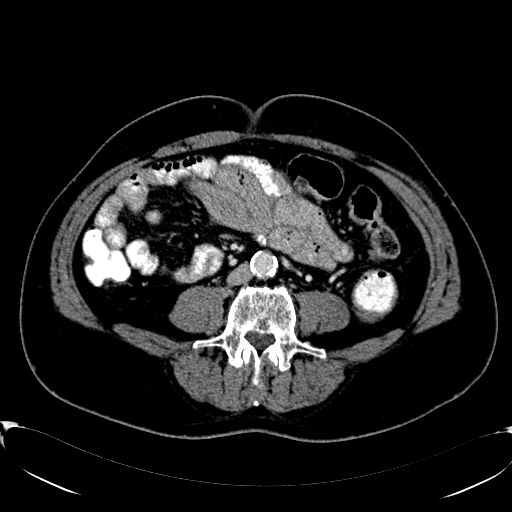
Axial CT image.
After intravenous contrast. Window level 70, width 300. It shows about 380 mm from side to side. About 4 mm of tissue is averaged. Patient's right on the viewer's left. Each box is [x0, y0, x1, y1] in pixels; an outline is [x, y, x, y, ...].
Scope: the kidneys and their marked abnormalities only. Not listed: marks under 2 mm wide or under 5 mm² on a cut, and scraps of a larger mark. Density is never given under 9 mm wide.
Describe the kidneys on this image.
The slice lies below the level of the kidney, by less than 3 cm; no kidney tissue is cut.